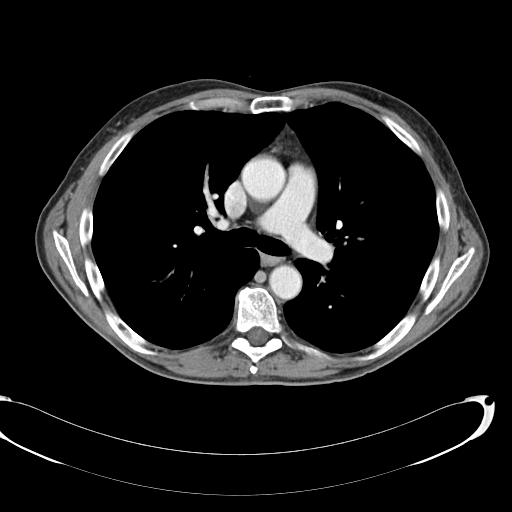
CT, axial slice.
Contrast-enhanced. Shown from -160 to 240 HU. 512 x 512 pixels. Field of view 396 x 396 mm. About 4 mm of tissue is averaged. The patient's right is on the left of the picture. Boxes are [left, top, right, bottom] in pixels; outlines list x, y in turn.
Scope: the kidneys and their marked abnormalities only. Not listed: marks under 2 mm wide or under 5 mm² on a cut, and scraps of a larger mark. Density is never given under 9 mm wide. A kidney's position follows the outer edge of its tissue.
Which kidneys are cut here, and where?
No kidney is on this slice, which lies roughly 15 cm above the level of the kidney.
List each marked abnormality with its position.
None.